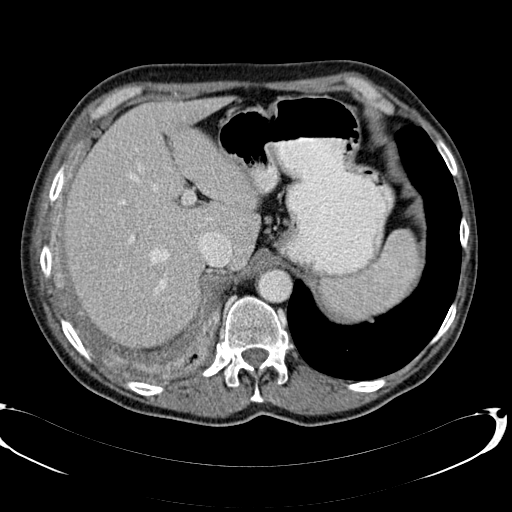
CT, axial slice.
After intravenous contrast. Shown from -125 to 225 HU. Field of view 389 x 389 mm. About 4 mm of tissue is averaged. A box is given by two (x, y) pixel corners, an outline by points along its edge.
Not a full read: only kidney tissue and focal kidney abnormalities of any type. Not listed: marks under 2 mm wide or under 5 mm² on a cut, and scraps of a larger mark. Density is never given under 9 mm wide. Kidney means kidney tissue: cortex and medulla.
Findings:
No kidney is on this slice, which lies less than 3 cm above the level of the kidney.